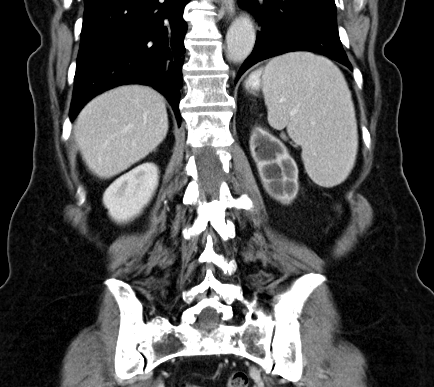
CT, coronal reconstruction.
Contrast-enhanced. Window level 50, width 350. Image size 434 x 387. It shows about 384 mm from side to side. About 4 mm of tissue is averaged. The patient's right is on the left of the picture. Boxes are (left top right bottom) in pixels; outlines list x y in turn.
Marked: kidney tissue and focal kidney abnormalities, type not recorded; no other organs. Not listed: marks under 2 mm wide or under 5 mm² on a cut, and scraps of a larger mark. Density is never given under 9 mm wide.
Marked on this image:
Right kidney (102 160 160 225). The left renal parenchyma is at (248 126 301 205).
No focal lesion is recorded in either kidney on this cut.